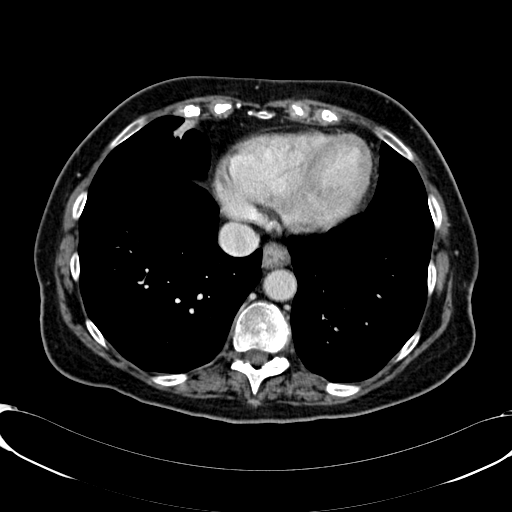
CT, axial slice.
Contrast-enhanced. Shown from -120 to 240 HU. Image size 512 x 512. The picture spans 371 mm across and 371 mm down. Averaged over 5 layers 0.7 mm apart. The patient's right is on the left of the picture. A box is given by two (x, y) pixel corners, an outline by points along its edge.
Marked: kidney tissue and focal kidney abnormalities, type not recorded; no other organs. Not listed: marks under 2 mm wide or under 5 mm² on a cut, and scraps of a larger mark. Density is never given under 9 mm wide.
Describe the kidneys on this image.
No kidney is on this slice, which lies about 4 cm above the level of the kidneys.